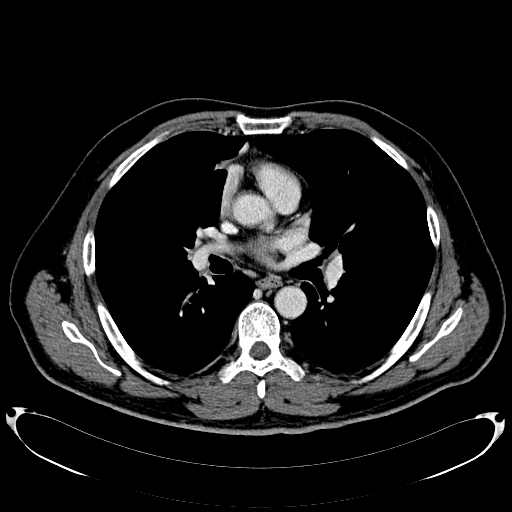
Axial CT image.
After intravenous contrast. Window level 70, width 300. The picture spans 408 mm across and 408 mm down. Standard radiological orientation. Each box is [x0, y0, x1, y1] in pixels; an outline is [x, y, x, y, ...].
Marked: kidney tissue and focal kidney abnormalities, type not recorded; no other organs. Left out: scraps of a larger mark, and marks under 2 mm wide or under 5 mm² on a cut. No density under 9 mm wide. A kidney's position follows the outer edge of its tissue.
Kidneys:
This slice is about 17 cm above the level of the kidneys and shows no kidney.